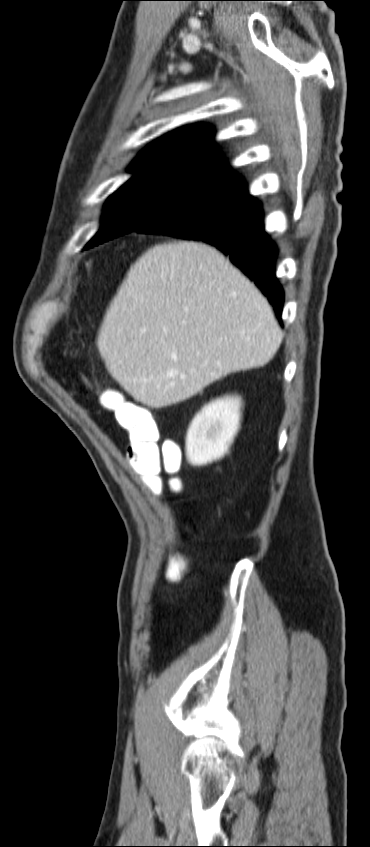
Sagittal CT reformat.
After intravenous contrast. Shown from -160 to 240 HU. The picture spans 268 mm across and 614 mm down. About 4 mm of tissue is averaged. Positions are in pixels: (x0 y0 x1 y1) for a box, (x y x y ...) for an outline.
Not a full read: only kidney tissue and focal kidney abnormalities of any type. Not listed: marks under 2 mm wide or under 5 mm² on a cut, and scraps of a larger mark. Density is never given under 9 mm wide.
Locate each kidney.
The right renal parenchyma is at (184 396 243 466).
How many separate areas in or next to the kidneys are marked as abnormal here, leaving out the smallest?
None.
No lesion is recorded in the right kidney on this cut.